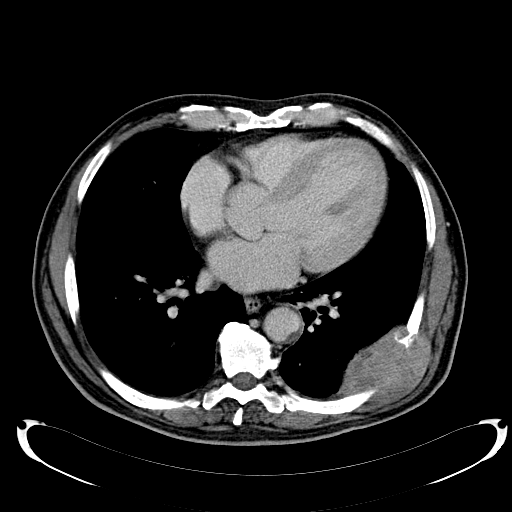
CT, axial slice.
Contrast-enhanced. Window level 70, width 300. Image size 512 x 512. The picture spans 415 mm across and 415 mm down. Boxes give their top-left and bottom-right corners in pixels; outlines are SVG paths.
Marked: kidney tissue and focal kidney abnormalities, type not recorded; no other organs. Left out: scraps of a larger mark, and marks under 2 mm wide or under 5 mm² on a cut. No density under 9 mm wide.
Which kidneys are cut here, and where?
This slice is about 13 cm above the level of the kidneys and shows no kidney.
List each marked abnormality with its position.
None.